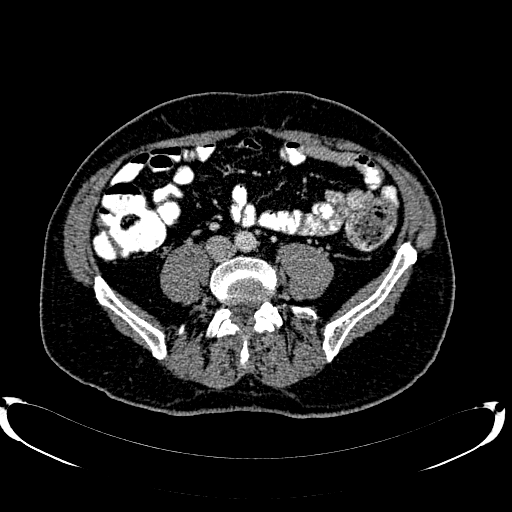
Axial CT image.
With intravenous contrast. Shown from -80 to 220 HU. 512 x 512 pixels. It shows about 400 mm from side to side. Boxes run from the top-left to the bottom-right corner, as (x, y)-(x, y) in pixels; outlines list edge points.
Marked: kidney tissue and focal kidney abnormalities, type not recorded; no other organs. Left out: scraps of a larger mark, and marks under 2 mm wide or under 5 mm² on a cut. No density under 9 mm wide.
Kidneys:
No kidney is on this slice, which lies about 3 cm below the level of the kidneys.